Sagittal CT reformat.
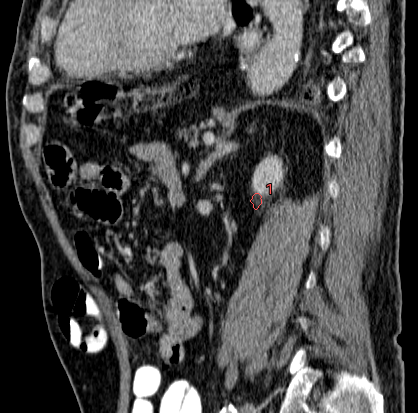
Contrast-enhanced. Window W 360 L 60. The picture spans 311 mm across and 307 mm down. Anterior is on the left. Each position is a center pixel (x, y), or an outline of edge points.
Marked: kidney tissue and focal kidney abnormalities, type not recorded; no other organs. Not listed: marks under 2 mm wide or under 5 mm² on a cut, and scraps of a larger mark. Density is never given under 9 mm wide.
Left kidney tissue: outline (268, 155) (275, 155) (283, 162) (284, 177) (281, 187) (275, 191) (275, 195) (271, 198) (268, 198) (266, 201) (260, 199) (260, 197) (256, 194) (251, 187) (251, 178) (258, 165).
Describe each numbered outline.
1. The left kidney has a focal lesion of 10 by 6 mm.